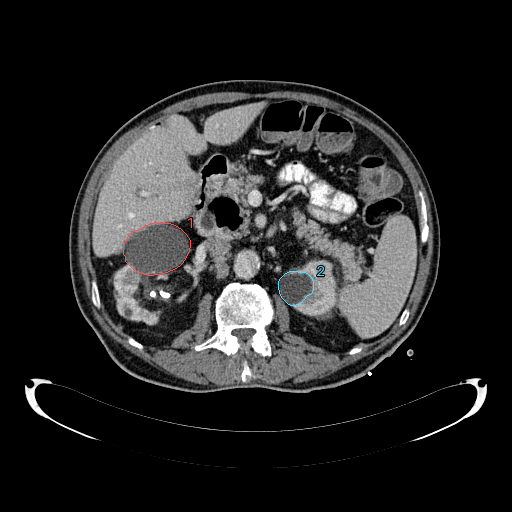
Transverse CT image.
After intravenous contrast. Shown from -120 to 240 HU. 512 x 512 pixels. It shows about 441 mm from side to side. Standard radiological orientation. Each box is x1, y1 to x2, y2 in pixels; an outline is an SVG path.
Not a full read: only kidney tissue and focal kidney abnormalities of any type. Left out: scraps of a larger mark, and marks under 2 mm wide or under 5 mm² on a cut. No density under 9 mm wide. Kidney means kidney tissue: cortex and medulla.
Right kidney tissue: outline M127 263L135 269L149 274L141 281L140 287L135 294V299L140 307L155 313L157 322L154 325H147L144 322H136L129 319L133 314V312L130 309L126 308L124 310L125 316H122L118 311V307L115 302L114 295L118 296L120 293L117 290H114V274L116 272L117 274L122 268L125 267Z. Left kidney tissue: outline M317 259L328 261L333 264L334 267L333 278L336 286V305L335 309L332 311L333 314L331 315L333 318L309 317L296 312L298 311L293 310L290 307V304L300 302L312 290V282L307 275L291 272L305 263Z, cut through its upper pole.
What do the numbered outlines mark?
1. 56 by 42 mm abnormality of the right kidney, mean about 15 HU, close to water in density, darker than the nearby kidney tissue (about 80 HU).
2. 29 by 26 mm abnormality of the left kidney, medial part, attenuation near 0 HU, close to water in density.
Marked but not outlined on the picture:
The right kidney has an abnormality of 6 by 5 mm, lateral part, at x1=113 y1=289 x2=121 y2=297.
Abnormality of the right kidney, at x1=123 y1=307 x2=134 y2=319; only its edge is cut here.
Right renal abnormality, at x1=154 y1=312 x2=160 y2=318; smaller than 5 mm in this plane.